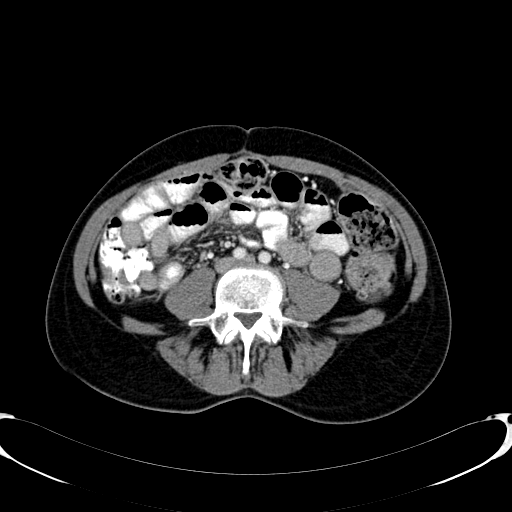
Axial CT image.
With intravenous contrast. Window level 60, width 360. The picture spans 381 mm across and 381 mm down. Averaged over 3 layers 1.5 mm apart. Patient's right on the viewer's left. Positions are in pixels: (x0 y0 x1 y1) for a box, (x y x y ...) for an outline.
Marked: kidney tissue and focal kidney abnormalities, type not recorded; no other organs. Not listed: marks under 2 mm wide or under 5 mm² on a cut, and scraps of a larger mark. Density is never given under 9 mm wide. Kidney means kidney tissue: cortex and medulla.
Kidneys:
The slice lies below the level of the kidneys, by roughly 3 cm; no kidney tissue is cut.